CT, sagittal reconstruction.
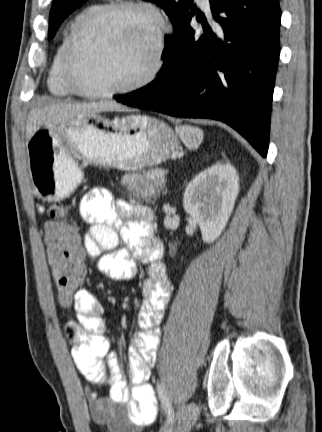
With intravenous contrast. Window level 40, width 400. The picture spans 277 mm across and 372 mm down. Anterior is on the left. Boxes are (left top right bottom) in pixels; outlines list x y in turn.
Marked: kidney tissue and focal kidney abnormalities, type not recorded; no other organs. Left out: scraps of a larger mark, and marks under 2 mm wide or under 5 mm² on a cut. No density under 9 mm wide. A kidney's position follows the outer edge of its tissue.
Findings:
Left kidney tissue: outline (218 160 226 160 228 162 231 162 239 176 240 188 235 201 233 212 224 230 213 242 204 242 199 227 194 221 192 221 190 216 183 207 183 197 185 188 188 185 188 183 199 172).
The left kidney shows no marked focal lesion here.